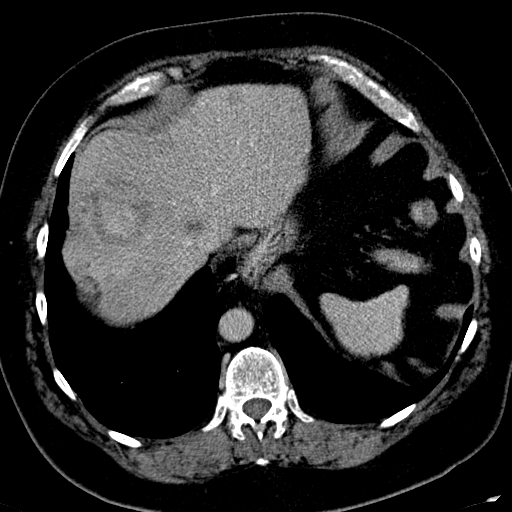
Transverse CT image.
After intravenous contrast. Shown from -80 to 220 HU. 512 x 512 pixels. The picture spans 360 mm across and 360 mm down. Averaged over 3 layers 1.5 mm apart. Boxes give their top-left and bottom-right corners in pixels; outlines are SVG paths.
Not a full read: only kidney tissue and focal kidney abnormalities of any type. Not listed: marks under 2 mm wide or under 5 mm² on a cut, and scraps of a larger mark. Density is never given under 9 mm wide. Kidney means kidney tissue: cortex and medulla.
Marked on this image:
The slice lies above the level of the kidneys, by roughly 4 cm; no kidney tissue is cut.